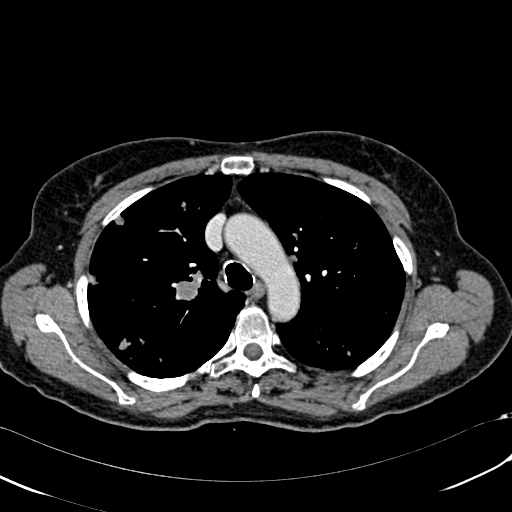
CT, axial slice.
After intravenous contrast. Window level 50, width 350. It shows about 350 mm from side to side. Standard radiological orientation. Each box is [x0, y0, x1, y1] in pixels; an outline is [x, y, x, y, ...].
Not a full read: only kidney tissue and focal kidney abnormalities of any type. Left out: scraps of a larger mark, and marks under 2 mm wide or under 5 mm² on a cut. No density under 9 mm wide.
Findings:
No kidney is on this slice, which lies roughly 19 cm above the level of the kidneys.